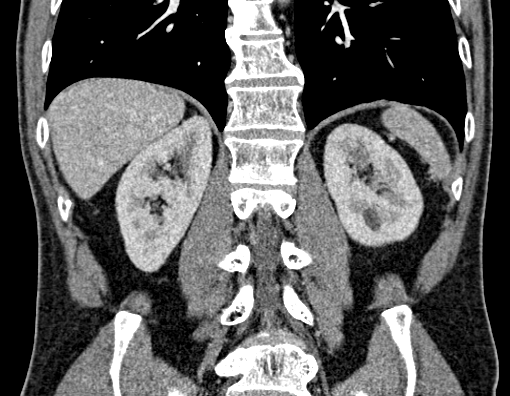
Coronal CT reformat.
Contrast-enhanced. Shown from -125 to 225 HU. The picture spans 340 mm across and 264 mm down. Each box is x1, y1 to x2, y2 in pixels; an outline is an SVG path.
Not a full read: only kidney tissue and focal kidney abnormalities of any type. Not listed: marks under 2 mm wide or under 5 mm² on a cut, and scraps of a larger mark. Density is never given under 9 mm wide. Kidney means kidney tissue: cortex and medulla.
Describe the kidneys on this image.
Right kidney tissue: x1=113 y1=114 x2=214 y2=274. Left kidney tissue: x1=323 y1=121 x2=425 y2=246.
The right kidney shows no marked lesion here.